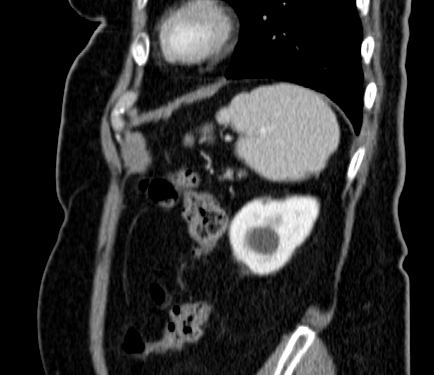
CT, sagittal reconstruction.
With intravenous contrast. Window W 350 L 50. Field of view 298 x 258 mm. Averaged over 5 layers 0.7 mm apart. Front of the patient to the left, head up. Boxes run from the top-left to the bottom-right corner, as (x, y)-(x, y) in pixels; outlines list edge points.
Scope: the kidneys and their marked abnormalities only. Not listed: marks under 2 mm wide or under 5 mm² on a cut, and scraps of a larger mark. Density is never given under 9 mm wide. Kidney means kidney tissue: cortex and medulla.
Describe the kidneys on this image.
Left kidney tissue: outline (291, 196) (306, 196) (311, 197) (315, 200) (317, 204) (317, 213) (314, 219) (313, 227) (309, 235) (295, 250) (285, 265) (268, 275) (255, 275) (248, 271) (244, 265) (239, 263) (234, 256) (229, 240) (230, 223) (244, 206) (255, 199) (282, 200).
The left kidney has an abnormality of 24 x 20 mm, at (245, 226)-(280, 256); average density 15 HU, darker than the nearby kidney tissue (about 175 HU).